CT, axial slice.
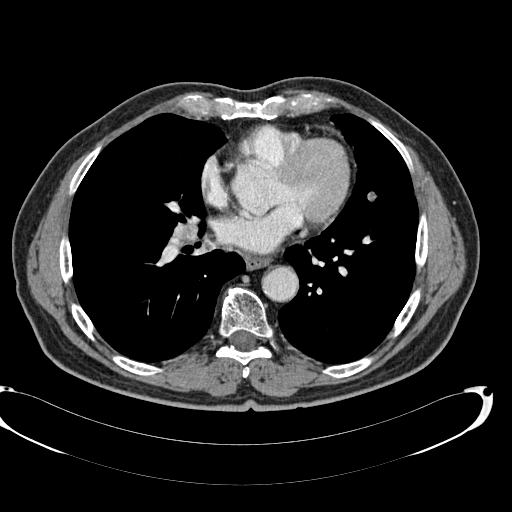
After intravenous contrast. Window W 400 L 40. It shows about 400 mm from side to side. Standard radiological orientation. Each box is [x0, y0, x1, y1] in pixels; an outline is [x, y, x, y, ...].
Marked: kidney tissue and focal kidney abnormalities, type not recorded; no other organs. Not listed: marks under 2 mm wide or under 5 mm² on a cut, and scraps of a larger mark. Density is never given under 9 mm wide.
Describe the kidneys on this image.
The slice lies above the level of the kidney, by about 13 cm; no kidney tissue is cut.